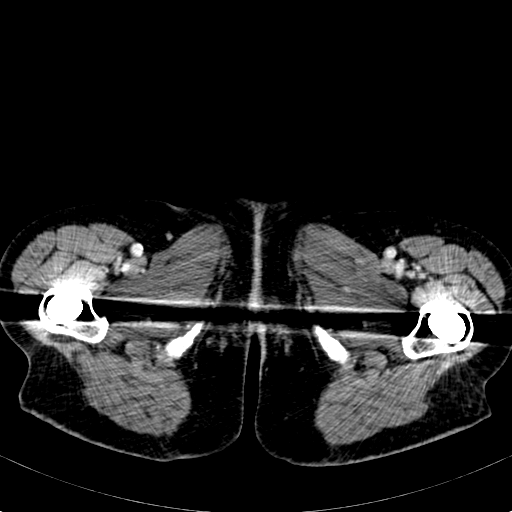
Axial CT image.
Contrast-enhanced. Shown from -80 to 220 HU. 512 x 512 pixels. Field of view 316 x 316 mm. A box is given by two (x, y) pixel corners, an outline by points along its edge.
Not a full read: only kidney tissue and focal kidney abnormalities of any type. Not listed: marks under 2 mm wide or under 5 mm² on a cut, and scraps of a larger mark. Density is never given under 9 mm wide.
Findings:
This slice is roughly 23 cm below the level of the kidneys and shows no kidney.